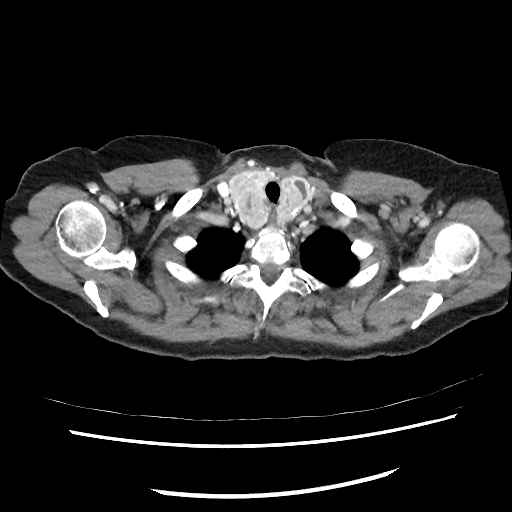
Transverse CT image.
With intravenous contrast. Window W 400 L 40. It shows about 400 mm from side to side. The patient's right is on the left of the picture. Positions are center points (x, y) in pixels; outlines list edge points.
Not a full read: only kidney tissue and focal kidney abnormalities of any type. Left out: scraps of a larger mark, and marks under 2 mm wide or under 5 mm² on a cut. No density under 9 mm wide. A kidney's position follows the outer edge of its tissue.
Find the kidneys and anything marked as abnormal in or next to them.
This slice is roughly 23 cm above the level of the kidneys and shows no kidney.